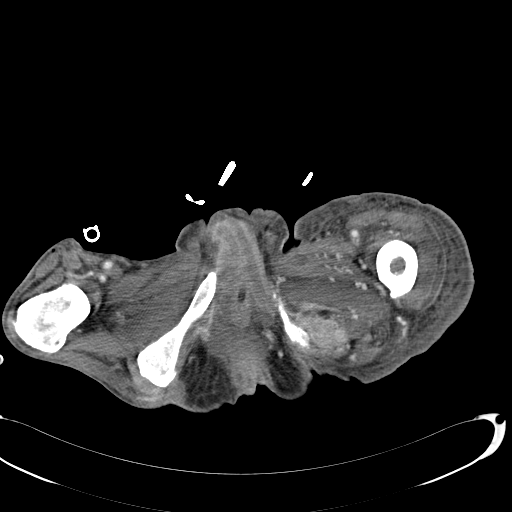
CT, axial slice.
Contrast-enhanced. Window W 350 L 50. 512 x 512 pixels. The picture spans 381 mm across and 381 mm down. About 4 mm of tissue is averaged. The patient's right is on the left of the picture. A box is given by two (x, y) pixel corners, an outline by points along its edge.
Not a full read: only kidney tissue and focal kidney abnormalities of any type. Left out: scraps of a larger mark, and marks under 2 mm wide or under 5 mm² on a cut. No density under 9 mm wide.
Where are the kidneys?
No kidney is on this slice, which lies about 18 cm below the level of the kidney.
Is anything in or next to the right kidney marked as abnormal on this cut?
No.
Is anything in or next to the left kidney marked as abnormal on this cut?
No.